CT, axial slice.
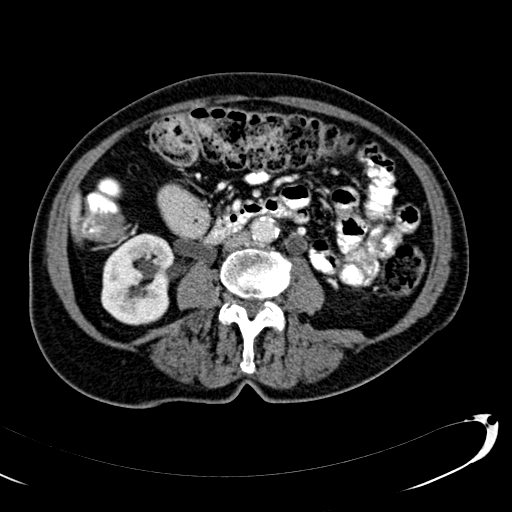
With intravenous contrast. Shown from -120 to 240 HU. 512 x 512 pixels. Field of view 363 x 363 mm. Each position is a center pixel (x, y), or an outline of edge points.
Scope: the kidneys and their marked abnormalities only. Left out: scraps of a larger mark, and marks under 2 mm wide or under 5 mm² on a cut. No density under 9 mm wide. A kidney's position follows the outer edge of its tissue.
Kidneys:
Right kidney tissue: outline (142, 234) (155, 235) (156, 237) (162, 238) (166, 241) (168, 246) (170, 246) (170, 249) (174, 254) (171, 267) (166, 270) (166, 275) (168, 276) (168, 306) (166, 307) (164, 315) (159, 319) (155, 320) (154, 322) (137, 324) (124, 323) (122, 320) (117, 319) (116, 317) (111, 315) (109, 311) (102, 305) (101, 292) (103, 287) (103, 270) (106, 266) (106, 262) (109, 260) (111, 255) (121, 245) (125, 244) (131, 238). This cut lies at the very end of the left kidney.
No lesion is recorded in the right kidney on this cut.